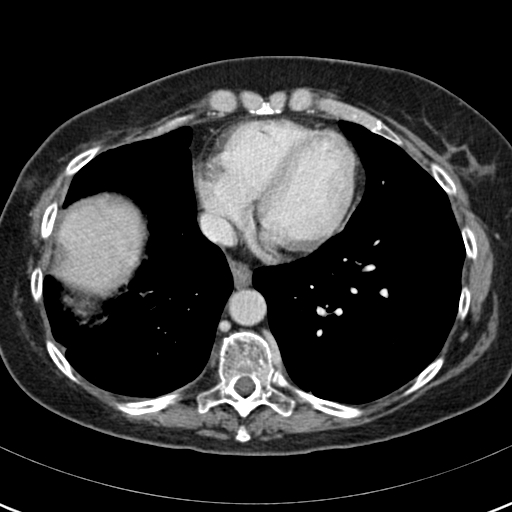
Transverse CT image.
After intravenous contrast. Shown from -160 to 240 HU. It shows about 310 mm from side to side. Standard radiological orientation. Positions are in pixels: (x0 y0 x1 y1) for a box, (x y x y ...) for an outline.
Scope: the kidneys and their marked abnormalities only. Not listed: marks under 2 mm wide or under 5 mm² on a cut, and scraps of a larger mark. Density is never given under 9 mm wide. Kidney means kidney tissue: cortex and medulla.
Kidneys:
This slice is about 7 cm above the level of the kidneys and shows no kidney.